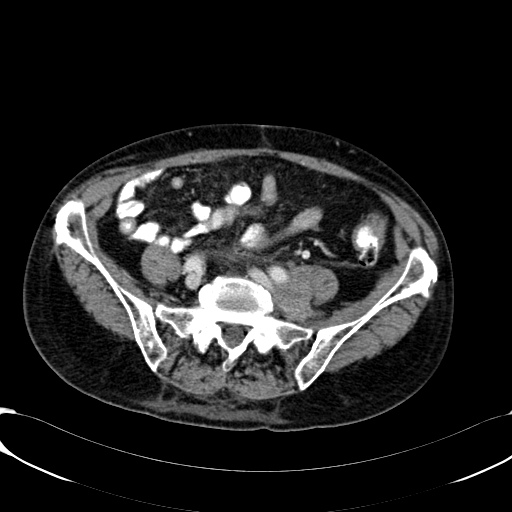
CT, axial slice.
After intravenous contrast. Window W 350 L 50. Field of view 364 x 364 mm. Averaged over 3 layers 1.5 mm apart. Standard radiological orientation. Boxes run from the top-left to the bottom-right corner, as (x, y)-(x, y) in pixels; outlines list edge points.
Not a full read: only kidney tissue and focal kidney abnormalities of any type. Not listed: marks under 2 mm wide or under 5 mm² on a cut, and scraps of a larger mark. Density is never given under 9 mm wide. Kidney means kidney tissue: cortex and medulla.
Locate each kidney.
No kidney is on this slice, which lies about 4 cm below the level of the kidneys.
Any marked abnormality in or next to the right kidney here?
No.
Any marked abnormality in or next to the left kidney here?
No.